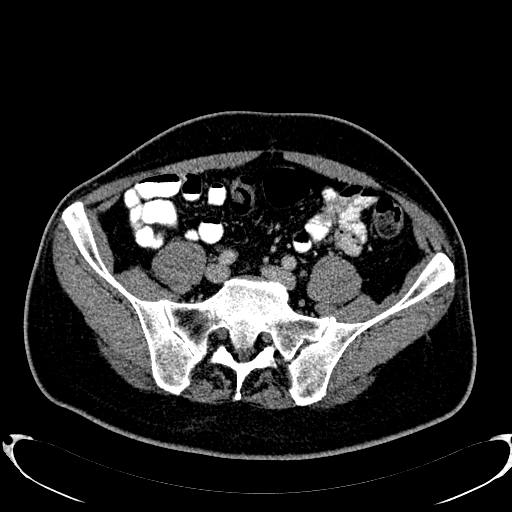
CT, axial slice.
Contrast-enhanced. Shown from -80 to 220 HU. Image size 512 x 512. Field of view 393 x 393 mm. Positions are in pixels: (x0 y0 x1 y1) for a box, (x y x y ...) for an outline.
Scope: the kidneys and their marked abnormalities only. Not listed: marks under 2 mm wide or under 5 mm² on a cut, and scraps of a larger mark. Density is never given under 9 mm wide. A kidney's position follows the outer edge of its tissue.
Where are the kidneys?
This slice is roughly 6 cm below the level of the kidneys and shows no kidney.
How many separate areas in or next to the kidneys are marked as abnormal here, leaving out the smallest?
None.